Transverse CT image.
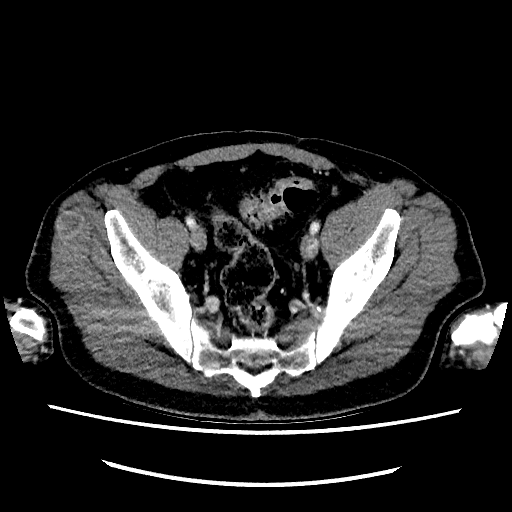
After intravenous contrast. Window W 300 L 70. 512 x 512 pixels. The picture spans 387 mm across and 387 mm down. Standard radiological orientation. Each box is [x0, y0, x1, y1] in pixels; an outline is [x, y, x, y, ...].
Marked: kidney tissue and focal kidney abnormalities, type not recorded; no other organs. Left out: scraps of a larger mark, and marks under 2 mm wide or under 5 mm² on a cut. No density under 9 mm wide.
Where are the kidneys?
This slice is roughly 13 cm below the level of the kidney and shows no kidney.
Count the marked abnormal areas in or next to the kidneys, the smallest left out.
None.